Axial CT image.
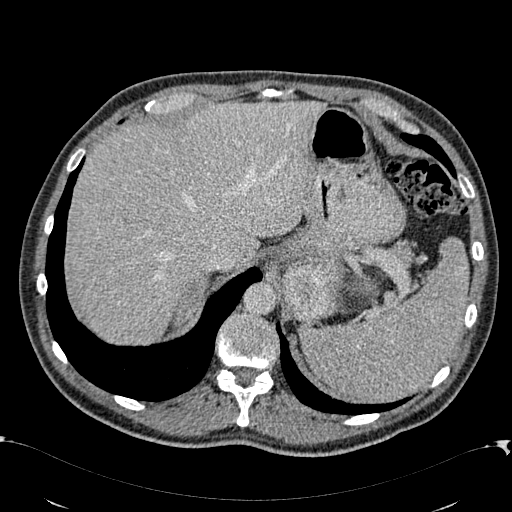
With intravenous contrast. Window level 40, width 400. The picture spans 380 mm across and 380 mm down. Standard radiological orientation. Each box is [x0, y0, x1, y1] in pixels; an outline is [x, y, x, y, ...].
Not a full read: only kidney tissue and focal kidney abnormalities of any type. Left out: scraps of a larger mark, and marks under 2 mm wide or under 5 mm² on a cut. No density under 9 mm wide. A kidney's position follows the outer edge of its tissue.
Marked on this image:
No right kidney on this image. No left kidney tissue is outlined on this cut, only the abnormality.
- Abnormality of the left kidney, 18 x 14 mm, at [353, 278, 379, 299].